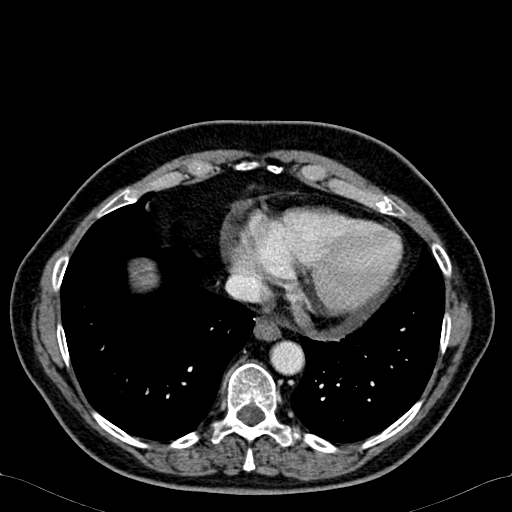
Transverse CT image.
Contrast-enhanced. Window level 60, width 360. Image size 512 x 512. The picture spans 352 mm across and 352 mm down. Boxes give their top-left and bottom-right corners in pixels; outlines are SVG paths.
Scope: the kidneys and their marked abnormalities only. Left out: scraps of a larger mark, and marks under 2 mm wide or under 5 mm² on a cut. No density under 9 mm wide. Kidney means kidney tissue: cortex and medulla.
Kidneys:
The slice lies above the level of the kidney, by roughly 7 cm; no kidney tissue is cut.